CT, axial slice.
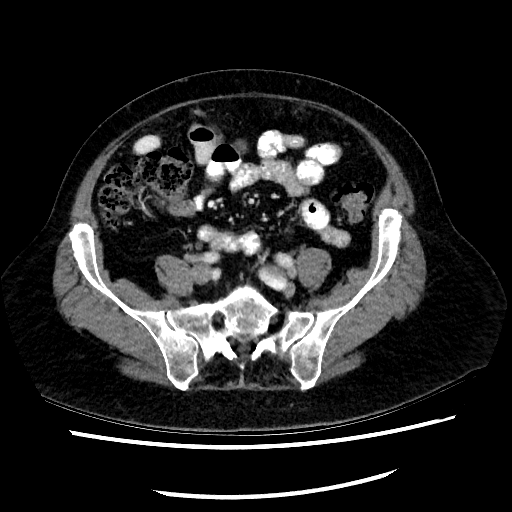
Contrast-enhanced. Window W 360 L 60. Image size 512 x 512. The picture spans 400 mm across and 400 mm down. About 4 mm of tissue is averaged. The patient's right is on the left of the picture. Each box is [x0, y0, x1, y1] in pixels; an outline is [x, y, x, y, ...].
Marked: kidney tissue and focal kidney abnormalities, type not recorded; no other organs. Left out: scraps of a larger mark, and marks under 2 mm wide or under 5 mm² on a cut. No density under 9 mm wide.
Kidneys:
The slice lies below the level of the kidneys, by roughly 4 cm; no kidney tissue is cut.